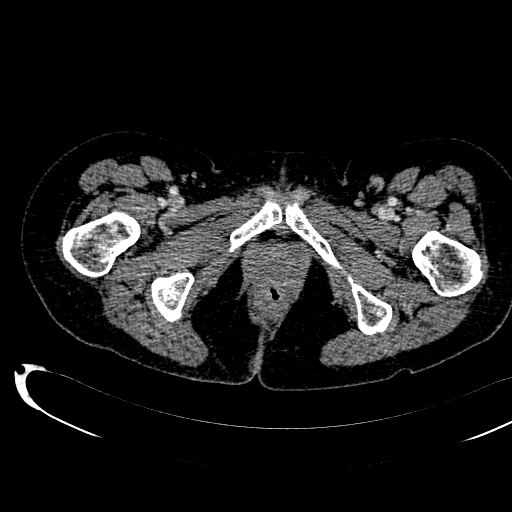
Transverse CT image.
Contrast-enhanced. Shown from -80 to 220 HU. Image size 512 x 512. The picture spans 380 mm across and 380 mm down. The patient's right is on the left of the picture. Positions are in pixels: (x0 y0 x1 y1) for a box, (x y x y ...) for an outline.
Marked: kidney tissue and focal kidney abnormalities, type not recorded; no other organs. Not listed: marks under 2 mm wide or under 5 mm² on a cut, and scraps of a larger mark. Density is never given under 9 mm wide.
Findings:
The slice lies below the level of the kidneys, by roughly 24 cm; no kidney tissue is cut.